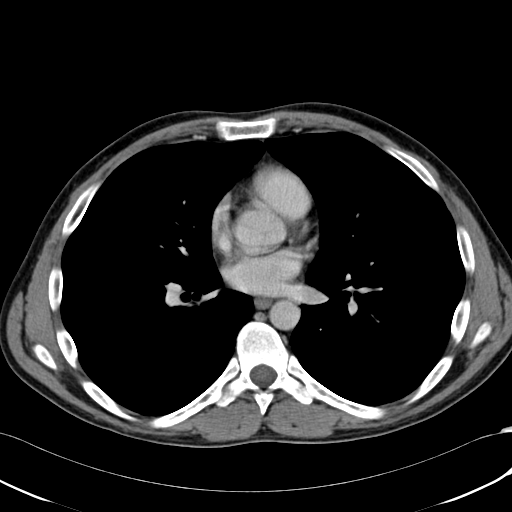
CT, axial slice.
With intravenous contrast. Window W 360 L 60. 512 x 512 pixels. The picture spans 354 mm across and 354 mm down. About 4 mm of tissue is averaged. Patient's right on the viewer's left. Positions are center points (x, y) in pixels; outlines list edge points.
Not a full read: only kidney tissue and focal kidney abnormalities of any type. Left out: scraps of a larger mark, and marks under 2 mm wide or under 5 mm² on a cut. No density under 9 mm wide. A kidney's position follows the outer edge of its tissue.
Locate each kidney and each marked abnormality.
No kidney is on this slice, which lies about 14 cm above the level of the kidneys.